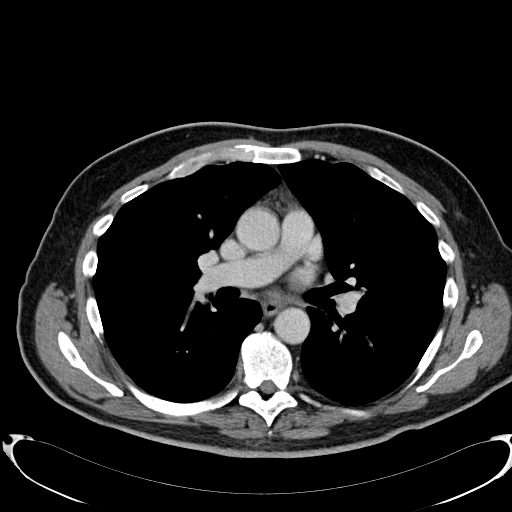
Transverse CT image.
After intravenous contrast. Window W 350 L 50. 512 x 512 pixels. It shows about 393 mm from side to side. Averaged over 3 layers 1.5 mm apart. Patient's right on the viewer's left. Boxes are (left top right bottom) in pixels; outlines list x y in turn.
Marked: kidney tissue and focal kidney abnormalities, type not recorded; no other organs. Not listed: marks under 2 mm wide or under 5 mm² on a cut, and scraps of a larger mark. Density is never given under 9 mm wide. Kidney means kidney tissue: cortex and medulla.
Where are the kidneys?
The slice lies above the level of the kidneys, by about 17 cm; no kidney tissue is cut.
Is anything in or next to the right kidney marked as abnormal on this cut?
No.
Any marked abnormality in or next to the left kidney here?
No.